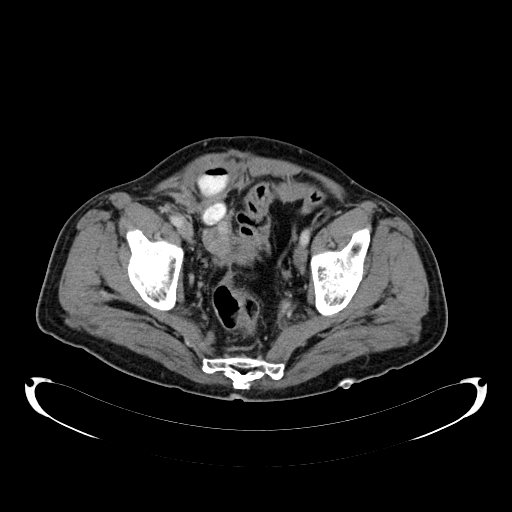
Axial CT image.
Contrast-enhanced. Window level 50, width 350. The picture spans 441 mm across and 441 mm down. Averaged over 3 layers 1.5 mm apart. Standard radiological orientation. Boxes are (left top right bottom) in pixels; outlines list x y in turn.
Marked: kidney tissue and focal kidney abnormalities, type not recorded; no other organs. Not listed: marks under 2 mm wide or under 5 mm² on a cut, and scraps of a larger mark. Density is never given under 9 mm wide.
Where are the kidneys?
The slice lies below the level of the kidneys, by about 9 cm; no kidney tissue is cut.
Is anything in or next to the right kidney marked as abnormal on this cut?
No.
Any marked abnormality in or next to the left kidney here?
No.